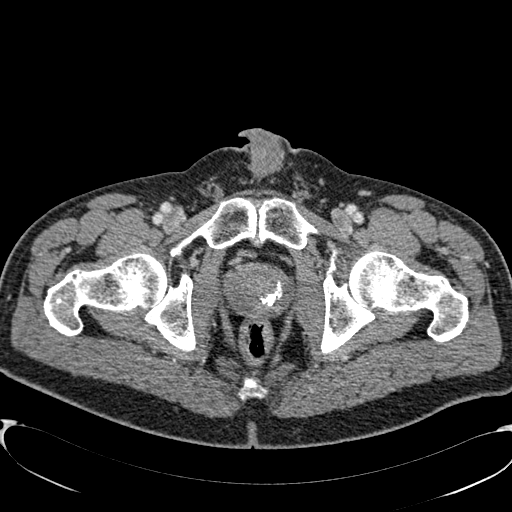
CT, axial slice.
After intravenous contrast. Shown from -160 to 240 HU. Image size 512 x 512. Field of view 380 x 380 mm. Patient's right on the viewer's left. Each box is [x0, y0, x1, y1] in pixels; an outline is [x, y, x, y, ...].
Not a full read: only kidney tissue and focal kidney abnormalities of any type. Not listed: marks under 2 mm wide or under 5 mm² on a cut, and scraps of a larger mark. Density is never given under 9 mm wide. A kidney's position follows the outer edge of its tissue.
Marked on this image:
This slice is about 20 cm below the level of the kidney and shows no kidney.